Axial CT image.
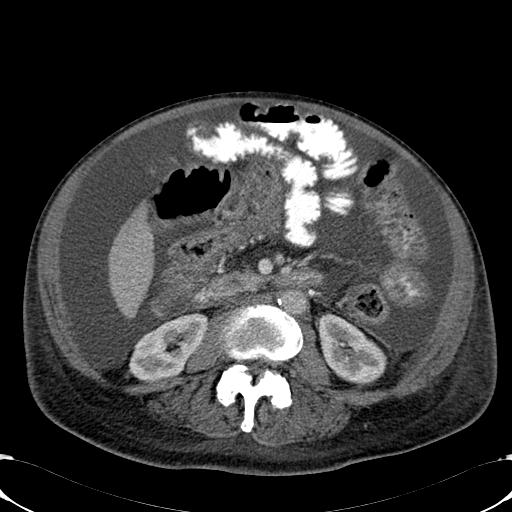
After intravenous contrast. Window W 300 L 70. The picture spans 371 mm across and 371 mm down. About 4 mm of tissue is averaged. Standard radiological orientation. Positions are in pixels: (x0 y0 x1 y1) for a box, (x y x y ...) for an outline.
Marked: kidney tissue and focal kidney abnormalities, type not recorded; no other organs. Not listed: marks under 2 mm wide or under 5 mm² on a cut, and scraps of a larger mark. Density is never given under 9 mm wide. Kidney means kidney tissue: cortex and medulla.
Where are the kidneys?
The right renal parenchyma is at (128 313 209 384). The left renal parenchyma is at (318 312 388 386); the slice crosses its lower pole.
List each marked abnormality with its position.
No focal abnormality is recorded in either kidney on this cut.